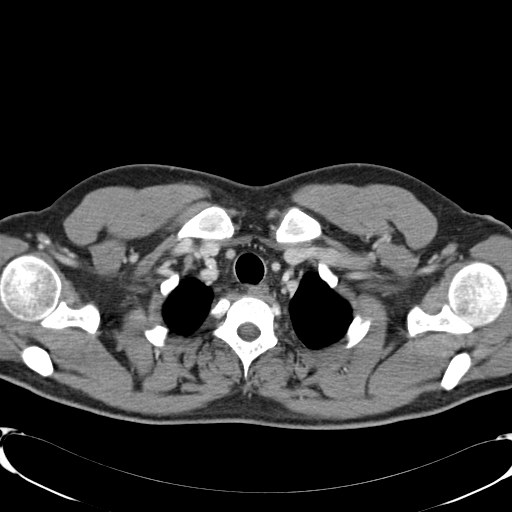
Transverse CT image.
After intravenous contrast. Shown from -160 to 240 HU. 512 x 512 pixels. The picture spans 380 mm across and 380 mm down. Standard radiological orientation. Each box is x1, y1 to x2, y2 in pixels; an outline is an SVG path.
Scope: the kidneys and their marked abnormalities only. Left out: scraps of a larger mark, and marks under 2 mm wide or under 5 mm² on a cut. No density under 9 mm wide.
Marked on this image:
This slice is roughly 24 cm above the level of the kidneys and shows no kidney.